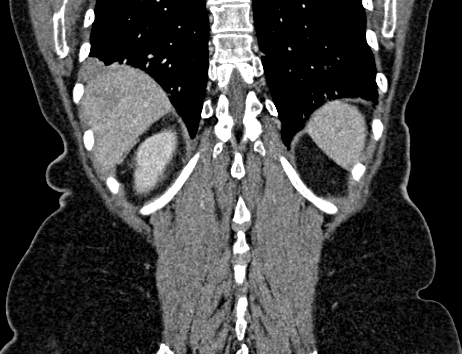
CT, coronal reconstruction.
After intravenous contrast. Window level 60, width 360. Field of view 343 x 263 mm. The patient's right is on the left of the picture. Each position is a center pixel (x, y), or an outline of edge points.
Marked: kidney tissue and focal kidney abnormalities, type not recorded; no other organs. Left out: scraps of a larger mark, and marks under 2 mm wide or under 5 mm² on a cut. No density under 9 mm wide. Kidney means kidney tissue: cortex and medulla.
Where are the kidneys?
Right kidney tissue: outline (163, 133) (171, 133) (176, 138) (169, 162) (162, 177) (154, 185) (153, 191) (138, 192) (135, 187) (136, 177) (138, 173) (136, 164) (136, 155) (138, 153) (138, 150) (151, 137). No left kidney on this image.
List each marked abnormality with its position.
None to list on this cut.